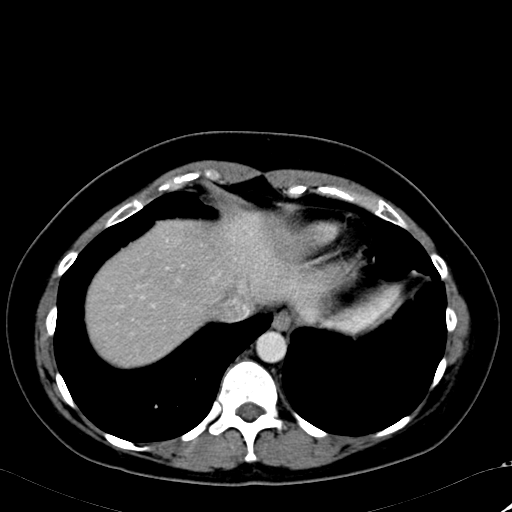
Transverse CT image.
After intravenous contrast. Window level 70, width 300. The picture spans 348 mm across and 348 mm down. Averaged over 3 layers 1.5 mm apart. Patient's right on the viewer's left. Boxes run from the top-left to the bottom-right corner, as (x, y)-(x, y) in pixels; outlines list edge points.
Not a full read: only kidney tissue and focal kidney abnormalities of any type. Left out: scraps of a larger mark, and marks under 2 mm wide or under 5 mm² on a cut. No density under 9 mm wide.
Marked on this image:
No kidney is on this slice, which lies about 3 cm above the level of the kidneys.